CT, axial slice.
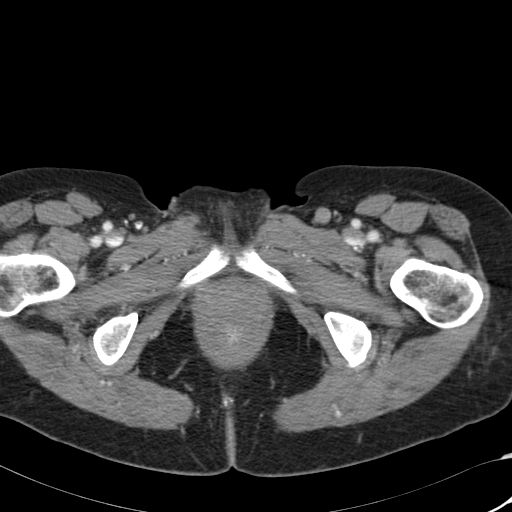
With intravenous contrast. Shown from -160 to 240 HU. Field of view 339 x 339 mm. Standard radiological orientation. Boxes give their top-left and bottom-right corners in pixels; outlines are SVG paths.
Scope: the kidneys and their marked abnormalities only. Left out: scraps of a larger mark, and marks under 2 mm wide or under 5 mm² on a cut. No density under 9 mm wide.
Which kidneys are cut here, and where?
No kidney is on this slice, which lies roughly 21 cm below the level of the kidney.
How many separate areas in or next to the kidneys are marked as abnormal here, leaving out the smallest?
None.